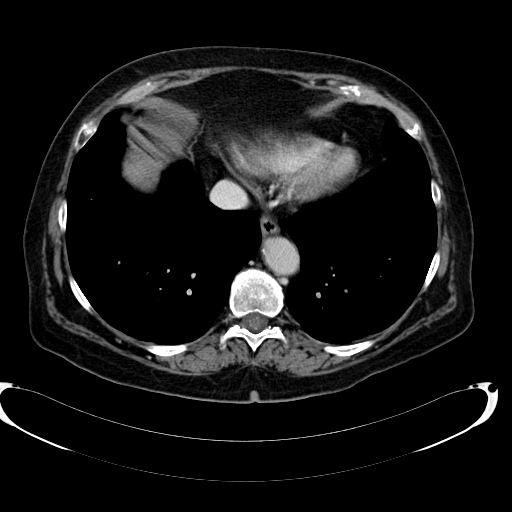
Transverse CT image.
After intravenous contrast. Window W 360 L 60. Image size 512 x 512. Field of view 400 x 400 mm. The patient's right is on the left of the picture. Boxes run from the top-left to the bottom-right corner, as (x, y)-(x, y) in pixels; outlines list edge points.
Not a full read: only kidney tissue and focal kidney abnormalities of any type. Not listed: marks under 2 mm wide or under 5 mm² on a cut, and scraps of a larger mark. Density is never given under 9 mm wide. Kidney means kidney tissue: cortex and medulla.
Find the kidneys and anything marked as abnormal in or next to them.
The slice lies above the level of the kidneys, by about 7 cm; no kidney tissue is cut.